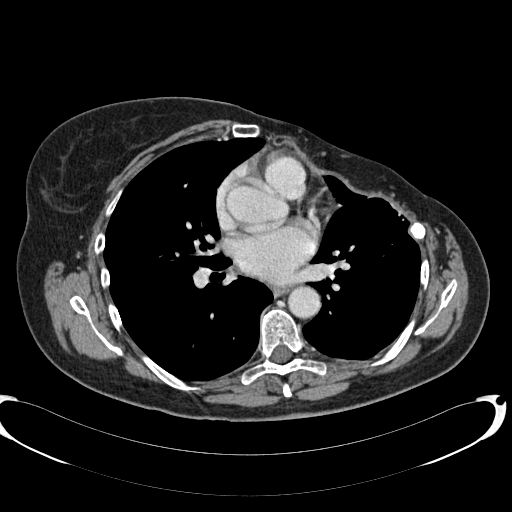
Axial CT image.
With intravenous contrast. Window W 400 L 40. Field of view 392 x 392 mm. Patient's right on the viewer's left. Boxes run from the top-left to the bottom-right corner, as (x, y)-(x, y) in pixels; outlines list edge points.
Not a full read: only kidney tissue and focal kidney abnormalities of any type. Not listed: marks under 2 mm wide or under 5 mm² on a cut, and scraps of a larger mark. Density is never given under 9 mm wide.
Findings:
No kidney is on this slice, which lies roughly 12 cm above the level of the kidneys.